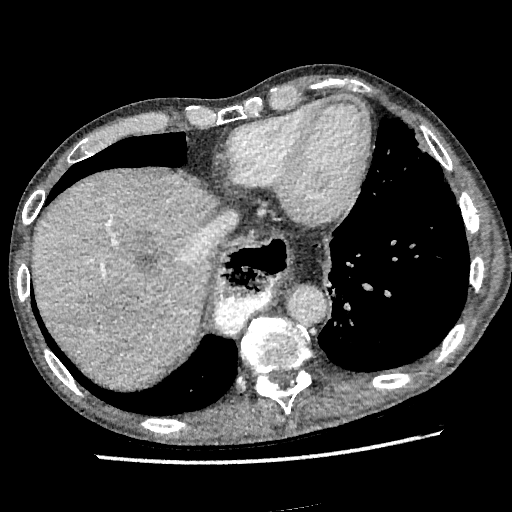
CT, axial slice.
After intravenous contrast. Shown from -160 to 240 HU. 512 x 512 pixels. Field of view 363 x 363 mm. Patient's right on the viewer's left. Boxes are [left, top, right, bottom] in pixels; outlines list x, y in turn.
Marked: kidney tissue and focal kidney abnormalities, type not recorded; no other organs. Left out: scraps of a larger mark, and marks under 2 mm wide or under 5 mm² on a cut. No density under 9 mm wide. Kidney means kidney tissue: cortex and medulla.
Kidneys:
No kidney is on this slice, which lies less than 3 cm above the level of the kidneys.